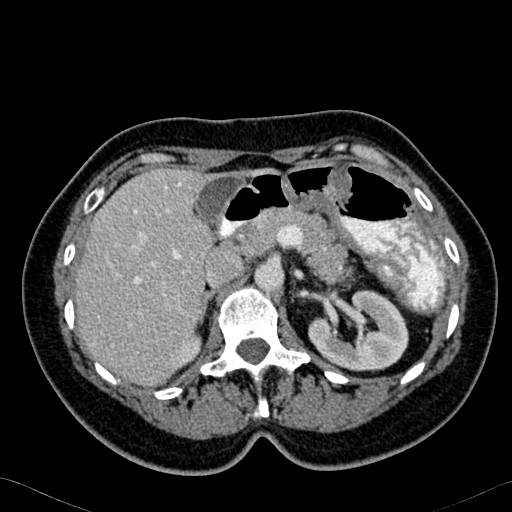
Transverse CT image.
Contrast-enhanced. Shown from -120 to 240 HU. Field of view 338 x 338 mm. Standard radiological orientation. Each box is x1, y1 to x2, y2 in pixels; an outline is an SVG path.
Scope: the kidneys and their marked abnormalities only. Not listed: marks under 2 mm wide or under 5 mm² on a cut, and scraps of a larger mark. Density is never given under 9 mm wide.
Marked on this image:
Right kidney x1=169 y1=334 x2=203 y2=369, at the level of its upper pole. Left kidney tissue: x1=307 y1=289 x2=410 y2=372, at the level of its interpolar region.
No lesion is recorded in either kidney on this cut.